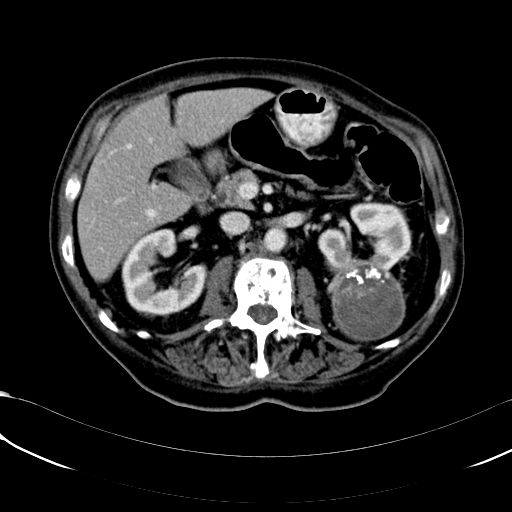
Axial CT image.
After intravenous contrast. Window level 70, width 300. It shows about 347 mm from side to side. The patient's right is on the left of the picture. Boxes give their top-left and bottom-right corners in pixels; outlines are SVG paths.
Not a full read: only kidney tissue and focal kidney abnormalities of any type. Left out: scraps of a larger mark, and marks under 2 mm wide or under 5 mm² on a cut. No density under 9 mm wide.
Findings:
Right kidney x1=120 y1=227 x2=209 y2=316; the slice crosses its middle third. Left kidney tissue: outline M362 204H387L389 206H396L393 207V208H399L396 211L400 214L405 226L407 223V227L409 229L410 251L408 252V250H407L406 254L392 267L391 271L371 263H355L346 267L339 274L332 269L330 264L324 260L322 252L318 246V238L323 232L337 230L345 236L346 243L354 253L353 255L355 257L362 259H368L371 257L373 255V250L375 249L373 239L368 234L361 232L357 228L351 214V210L354 206Z.
[{"finding": "focal lesion", "kidney": "left", "size": "54 x 52 mm", "density": "mean about 55 HU, lower than the kidney tissue beside it (about 90 HU), partly over 300 HU", "location": "outline M354 263H372L388 270L396 279L403 292L402 295L406 304V313L400 326L383 338L370 341L357 340L343 333L335 320L334 308L331 298L333 281L345 267Z"}]
No focal abnormality is marked in the right kidney on this image.